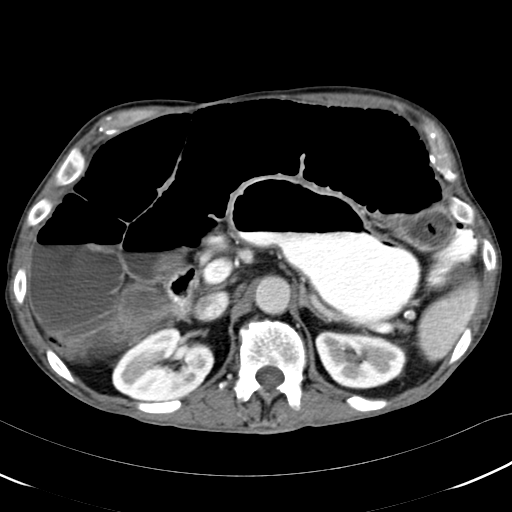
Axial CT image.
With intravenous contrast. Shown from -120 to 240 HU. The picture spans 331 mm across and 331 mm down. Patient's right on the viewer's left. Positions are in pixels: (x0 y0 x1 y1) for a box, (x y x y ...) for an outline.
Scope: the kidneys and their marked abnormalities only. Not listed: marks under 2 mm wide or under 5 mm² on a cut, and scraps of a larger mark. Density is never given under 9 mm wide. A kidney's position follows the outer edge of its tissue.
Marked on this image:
The right renal parenchyma is at (111 326 216 403), at the level of its middle third. The left renal parenchyma is at (314 331 405 390).
No focal abnormality is marked in either kidney on this image.